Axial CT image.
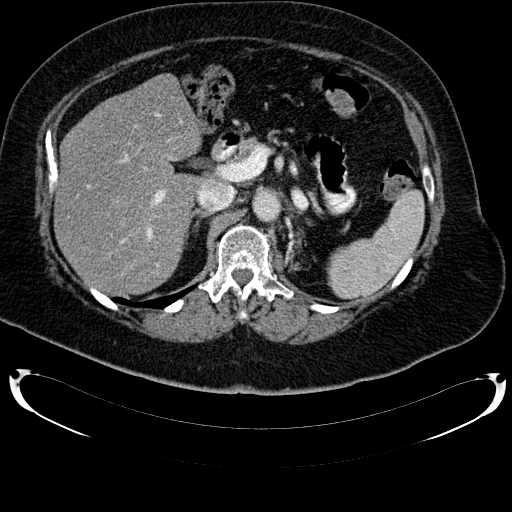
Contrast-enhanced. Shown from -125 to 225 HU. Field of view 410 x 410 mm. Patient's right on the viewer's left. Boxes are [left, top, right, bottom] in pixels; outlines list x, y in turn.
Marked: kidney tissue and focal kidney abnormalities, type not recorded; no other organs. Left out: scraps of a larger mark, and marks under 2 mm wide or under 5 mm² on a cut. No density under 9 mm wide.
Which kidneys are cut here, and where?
The slice lies above the level of the kidney, by less than 3 cm; no kidney tissue is cut.
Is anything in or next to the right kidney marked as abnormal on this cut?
No.
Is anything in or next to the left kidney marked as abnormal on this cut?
No.